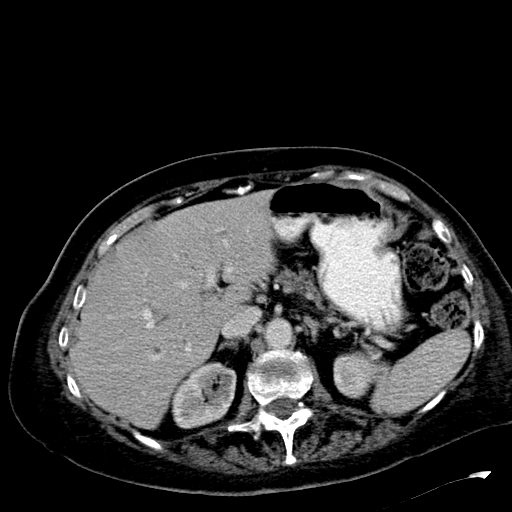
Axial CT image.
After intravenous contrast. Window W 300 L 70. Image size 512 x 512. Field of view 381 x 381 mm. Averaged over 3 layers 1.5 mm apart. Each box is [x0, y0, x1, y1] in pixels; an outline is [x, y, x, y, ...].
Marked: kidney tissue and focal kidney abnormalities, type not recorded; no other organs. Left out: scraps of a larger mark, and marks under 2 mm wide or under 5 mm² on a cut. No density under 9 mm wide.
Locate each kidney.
Right kidney tissue: [170, 361, 239, 431]; the slice crosses its upper pole. Left kidney tissue: [332, 353, 375, 398], cut through its upper pole.
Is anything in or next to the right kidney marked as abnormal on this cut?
No. No lesion is recorded in the right kidney on this cut.
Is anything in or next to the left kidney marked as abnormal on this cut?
No. No focal abnormality is marked in the left kidney on this image.